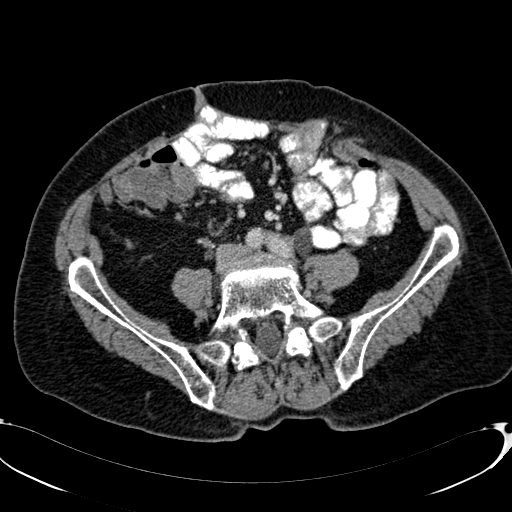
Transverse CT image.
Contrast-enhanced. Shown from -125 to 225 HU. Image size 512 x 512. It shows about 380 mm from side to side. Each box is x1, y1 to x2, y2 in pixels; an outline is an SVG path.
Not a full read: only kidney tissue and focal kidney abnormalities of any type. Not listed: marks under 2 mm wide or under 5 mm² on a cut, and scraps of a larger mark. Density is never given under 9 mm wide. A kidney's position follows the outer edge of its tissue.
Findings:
The slice lies below the level of the kidneys, by less than 3 cm; no kidney tissue is cut.